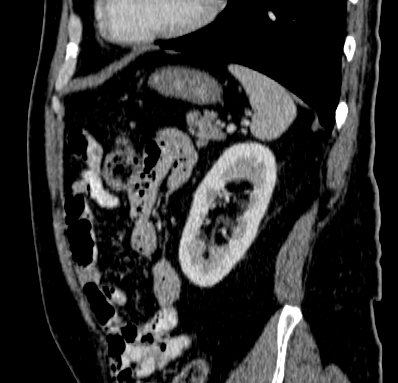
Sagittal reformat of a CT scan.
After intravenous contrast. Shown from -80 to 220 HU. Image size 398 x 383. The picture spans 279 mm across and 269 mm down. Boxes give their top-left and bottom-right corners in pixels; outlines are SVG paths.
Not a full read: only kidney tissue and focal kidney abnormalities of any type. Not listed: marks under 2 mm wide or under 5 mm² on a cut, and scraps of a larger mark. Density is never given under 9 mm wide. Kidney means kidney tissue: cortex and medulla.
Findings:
Left kidney x1=177 y1=139 x2=279 y2=291.
No focal abnormality is marked in the left kidney on this image.